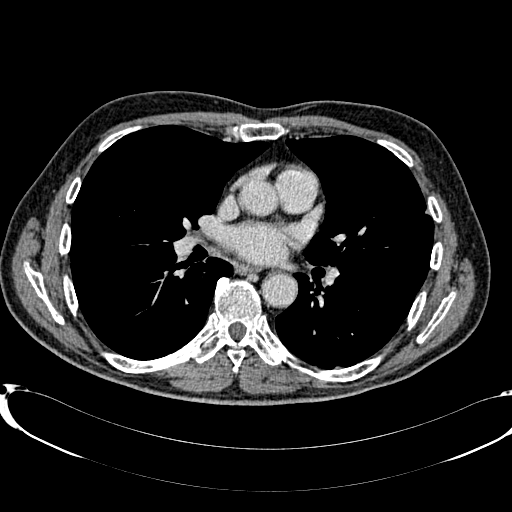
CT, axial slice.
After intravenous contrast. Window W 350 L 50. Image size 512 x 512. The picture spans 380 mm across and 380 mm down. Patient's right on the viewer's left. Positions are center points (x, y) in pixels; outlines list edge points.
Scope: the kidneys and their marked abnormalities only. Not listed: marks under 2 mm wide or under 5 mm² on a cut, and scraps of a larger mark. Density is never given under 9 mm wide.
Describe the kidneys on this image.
The slice lies above the level of the kidney, by roughly 18 cm; no kidney tissue is cut.